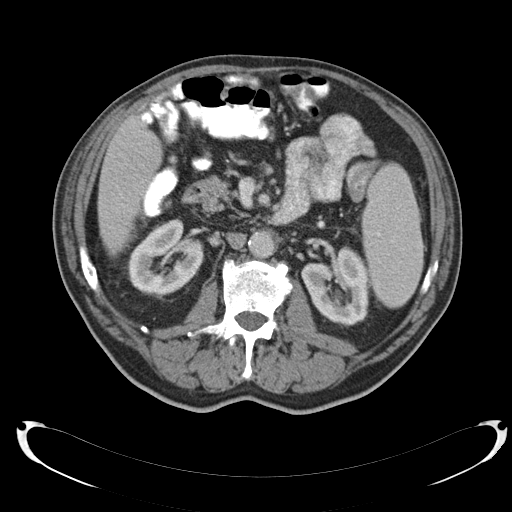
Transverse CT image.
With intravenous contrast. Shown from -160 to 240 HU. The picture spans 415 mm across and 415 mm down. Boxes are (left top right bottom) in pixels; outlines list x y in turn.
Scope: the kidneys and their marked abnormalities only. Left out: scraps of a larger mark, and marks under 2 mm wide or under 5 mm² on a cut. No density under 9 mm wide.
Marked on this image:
Right kidney tissue: outline (171 221 179 221 182 223 183 235 171 250 156 258 152 262 152 269 161 274 167 273 170 268 182 259 181 253 186 247 188 245 193 245 187 243 200 244 203 250 203 261 197 272 176 291 170 294 156 294 141 291 134 286 129 275 129 263 131 255 136 247 150 233), cut through its mid portion. Left kidney tissue: outline (343 248 353 250 358 255 365 266 366 278 368 279 368 287 366 288 366 289 368 290 368 307 366 308 366 316 363 321 353 324 352 326 345 326 344 324 328 320 317 310 316 307 313 305 311 297 308 294 305 284 303 283 301 274 303 266 307 264 312 263 330 266 331 278 326 282 326 285 328 287 328 295 334 301 338 300 343 306 346 305 352 296 350 295 349 288 345 285 337 270 338 253).
The left kidney shows no marked lesion here.